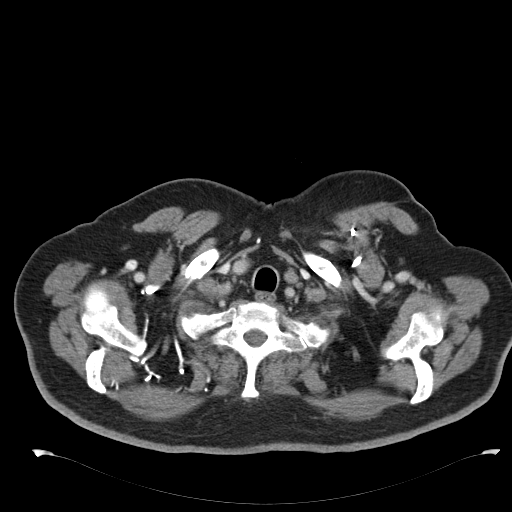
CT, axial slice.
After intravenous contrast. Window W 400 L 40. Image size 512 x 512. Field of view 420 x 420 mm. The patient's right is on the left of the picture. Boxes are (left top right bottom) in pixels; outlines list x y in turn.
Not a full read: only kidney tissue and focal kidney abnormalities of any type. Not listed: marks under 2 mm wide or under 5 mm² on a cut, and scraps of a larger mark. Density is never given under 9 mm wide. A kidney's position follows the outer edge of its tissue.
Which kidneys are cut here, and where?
No kidney is on this slice, which lies about 26 cm above the level of the kidneys.
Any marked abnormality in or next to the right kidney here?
No.
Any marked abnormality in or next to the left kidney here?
No.